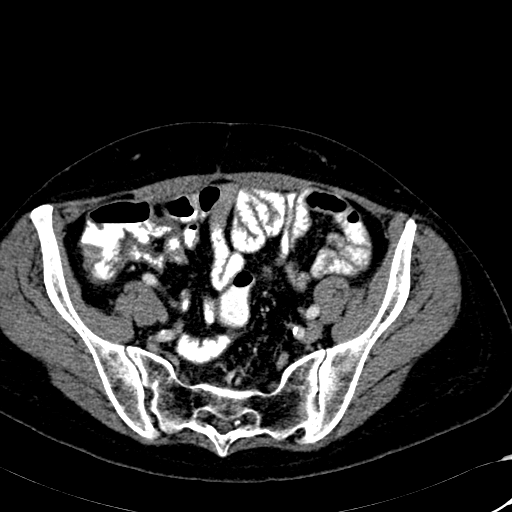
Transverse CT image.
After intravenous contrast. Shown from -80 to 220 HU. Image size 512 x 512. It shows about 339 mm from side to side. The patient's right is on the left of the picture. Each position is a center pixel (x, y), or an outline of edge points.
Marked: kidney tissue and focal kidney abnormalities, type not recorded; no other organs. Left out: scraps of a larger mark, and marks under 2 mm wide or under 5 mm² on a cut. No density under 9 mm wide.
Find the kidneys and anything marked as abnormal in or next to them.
This slice is roughly 9 cm below the level of the kidney and shows no kidney.